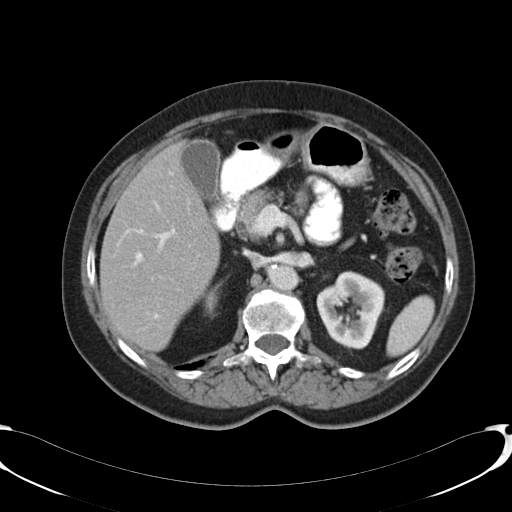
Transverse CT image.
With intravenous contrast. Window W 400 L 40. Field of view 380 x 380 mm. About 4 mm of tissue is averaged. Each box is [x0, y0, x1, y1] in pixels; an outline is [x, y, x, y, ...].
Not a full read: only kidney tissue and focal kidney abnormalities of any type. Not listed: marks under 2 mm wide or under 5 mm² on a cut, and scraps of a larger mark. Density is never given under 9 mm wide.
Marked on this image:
Right kidney tissue: outline [218, 280, 223, 281, 225, 287, 221, 294, 221, 301, 216, 310, 216, 312, 213, 315, 209, 315, 206, 314, 205, 311, 203, 310, 203, 299, 205, 297, 206, 293, 212, 288, 212, 286], at the level of its upper pole. Left kidney tissue: outline [342, 272, 354, 272, 355, 274, 364, 276, 365, 278, 379, 284, 384, 292, 383, 310, 381, 311, 379, 318, 377, 319, 375, 331, 373, 332, 371, 341, 365, 348, 349, 348, 348, 346, 342, 345, 339, 342, 333, 340, 327, 333, 325, 324, 323, 323, 321, 316, 319, 315, 317, 305, 317, 297, 319, 292, 321, 292, 327, 287, 333, 286, 335, 280], cut through its mid portion.
No focal abnormality is marked in either kidney on this image.